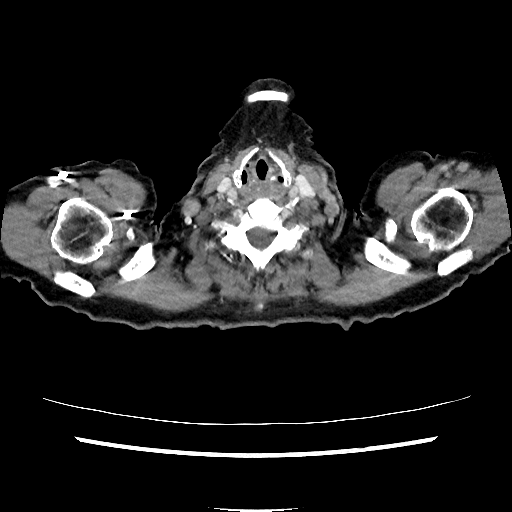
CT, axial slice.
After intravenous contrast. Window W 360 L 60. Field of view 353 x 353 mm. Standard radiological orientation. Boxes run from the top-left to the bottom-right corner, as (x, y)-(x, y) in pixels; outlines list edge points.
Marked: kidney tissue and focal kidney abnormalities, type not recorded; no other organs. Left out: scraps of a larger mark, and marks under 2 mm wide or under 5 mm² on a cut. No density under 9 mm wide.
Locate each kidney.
No kidney is on this slice, which lies roughly 27 cm above the level of the kidneys.
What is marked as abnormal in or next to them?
None.